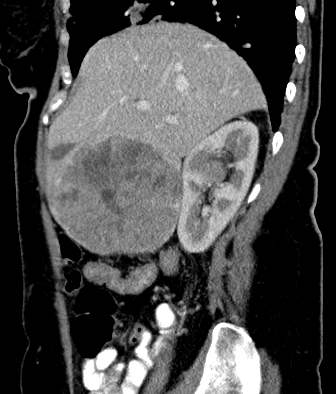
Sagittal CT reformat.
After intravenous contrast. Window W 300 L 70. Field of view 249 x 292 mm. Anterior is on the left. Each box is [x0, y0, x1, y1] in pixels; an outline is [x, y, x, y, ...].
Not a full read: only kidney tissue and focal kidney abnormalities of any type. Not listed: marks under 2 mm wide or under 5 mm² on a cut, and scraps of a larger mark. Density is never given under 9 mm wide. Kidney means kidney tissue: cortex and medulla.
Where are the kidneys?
Right kidney [176, 116, 261, 256].
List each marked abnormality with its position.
- The right kidney has a focal abnormality of 22 x 20 mm, anterior part, outline [209, 148, 212, 149, 215, 156, 215, 160, 218, 164, 218, 168, 216, 171, 210, 175, 198, 175, 192, 172, 190, 166, 190, 160, 192, 157, 197, 151]; mean about 65 HU, lower than the kidney tissue beside it (about 105 HU).